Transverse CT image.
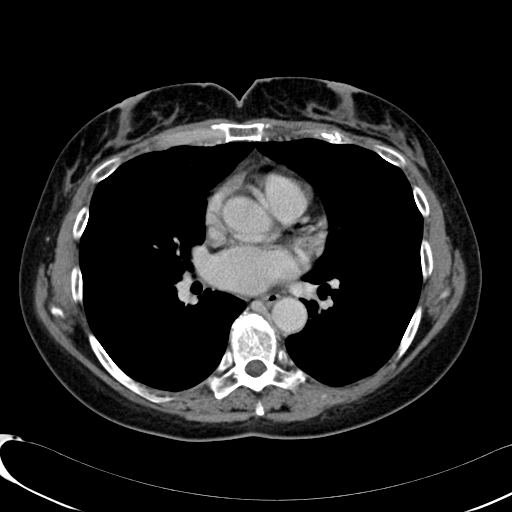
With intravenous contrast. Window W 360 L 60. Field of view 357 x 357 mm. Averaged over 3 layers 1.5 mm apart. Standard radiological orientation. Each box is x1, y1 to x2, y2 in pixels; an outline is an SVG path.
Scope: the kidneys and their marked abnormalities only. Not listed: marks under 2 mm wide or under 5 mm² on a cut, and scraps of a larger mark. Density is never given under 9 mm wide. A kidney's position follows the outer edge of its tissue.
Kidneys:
No kidney is on this slice, which lies about 12 cm above the level of the kidneys.